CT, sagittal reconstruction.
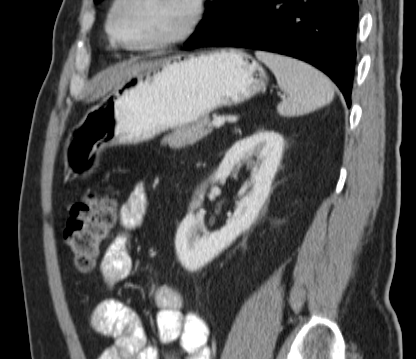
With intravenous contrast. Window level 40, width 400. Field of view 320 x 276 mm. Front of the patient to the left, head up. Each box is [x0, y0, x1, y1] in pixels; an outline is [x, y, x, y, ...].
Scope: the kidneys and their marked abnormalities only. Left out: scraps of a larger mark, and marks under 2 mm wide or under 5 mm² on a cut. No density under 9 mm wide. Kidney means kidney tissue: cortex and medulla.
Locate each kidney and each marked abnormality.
The left renal parenchyma is at [174, 129, 286, 272].
No focal abnormality is marked in the left kidney on this image.